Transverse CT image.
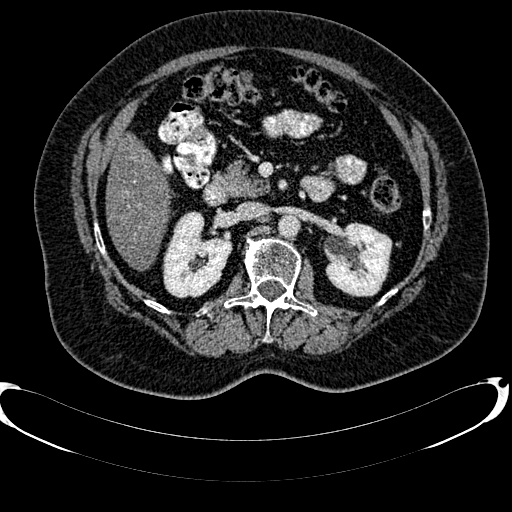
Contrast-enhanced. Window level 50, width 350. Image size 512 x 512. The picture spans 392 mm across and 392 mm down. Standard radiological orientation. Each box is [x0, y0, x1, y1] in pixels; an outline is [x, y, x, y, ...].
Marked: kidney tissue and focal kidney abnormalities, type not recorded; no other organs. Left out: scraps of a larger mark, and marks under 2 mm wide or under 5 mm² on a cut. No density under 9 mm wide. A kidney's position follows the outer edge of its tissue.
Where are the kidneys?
Right kidney [162, 211, 234, 300]. Left kidney [325, 221, 393, 298], at the level of its interpolar region.
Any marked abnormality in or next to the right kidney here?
No. The right kidney shows no marked focal abnormality here.
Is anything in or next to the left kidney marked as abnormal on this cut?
No. No focal abnormality is marked in the left kidney on this image.